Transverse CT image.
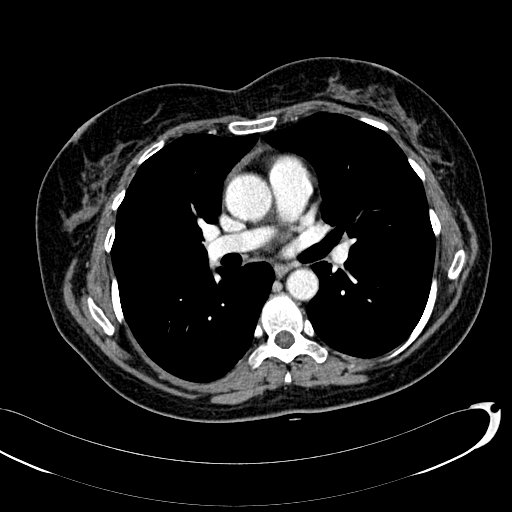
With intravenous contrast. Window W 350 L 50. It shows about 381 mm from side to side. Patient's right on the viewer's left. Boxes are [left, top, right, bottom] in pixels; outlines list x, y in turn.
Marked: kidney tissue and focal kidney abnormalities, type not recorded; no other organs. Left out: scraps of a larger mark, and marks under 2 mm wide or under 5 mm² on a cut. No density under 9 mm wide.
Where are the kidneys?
The slice lies above the level of the kidneys, by roughly 15 cm; no kidney tissue is cut.
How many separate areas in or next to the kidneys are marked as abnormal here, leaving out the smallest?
None.